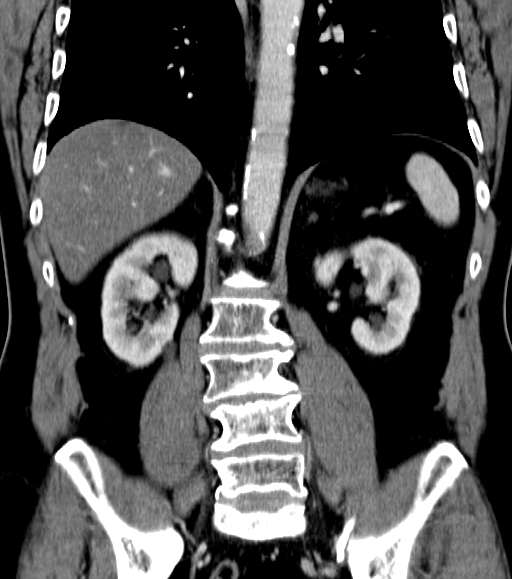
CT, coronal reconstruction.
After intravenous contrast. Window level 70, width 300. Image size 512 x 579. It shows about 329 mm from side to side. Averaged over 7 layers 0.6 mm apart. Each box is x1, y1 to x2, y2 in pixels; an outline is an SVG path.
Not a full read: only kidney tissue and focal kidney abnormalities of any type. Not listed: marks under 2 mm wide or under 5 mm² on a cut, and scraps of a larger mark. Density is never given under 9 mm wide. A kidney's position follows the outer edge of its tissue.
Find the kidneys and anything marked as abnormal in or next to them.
Right kidney tissue: outline M157 235L171 236L178 240L189 243L194 247L197 256V268L190 283L187 285H180L176 282L170 260L163 253L162 252L156 258L149 262L145 267L148 274L158 290V294L151 301H147L142 298H134L129 299L127 301V328L133 334H138L143 329L151 325L165 311L166 307L170 305H174L178 309L179 316L174 330L173 340L166 345L162 354L159 355L149 364L138 366L127 363L121 359L113 352L104 339V322L101 317L102 292L105 280L108 276V273L113 267L116 258L137 239L145 236Z. Left kidney tissue: in two parts, outline M335 252L343 253V260L341 262L340 268L329 282H322L320 280H318L316 271L321 265L322 260L327 255Z and outline M367 240H383L393 245H398L416 270L421 283L418 306L410 316L407 333L404 341L394 350L384 355L362 348L350 333L351 325L356 320L362 319L368 321L371 325H375L383 321L386 313V305L388 298L392 294L398 292V287L392 281H390L386 296L382 297L378 303L369 302V296L365 288V285L368 283L367 281L360 270L357 258L350 254L352 250L351 248Z.
- 12 by 8 mm abnormality of the right kidney, medial lower pole, at x1=161 y1=340 x2=177 y2=360.
No abnormality is recorded in the left kidney on this cut.